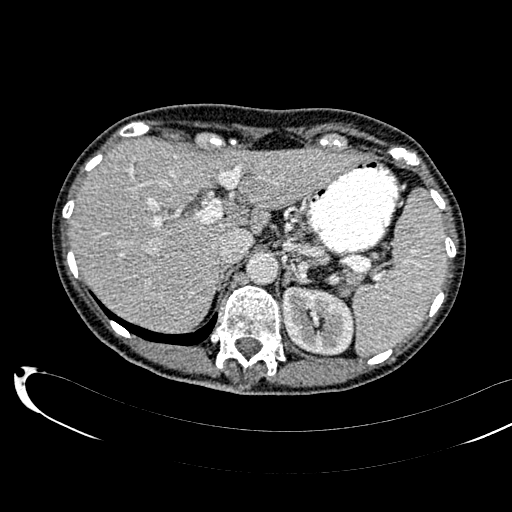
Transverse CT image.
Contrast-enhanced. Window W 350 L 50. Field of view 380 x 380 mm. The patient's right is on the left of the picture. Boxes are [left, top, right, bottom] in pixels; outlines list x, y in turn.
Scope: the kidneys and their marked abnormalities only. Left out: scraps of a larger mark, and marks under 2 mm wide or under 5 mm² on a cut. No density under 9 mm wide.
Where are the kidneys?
No right kidney on this image. Left kidney tissue: [281, 285, 355, 357].
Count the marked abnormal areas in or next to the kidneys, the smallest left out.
None.
No focal abnormality is recorded in the left kidney on this cut.